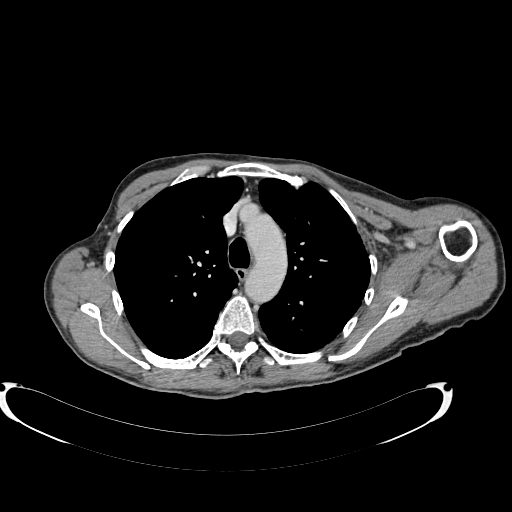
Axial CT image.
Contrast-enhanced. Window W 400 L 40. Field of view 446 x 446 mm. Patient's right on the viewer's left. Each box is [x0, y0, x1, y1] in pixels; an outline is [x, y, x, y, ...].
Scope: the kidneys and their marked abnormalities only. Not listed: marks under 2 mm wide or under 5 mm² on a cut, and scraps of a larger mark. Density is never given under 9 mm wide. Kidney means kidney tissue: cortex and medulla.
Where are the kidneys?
The slice lies above the level of the kidneys, by roughly 21 cm; no kidney tissue is cut.
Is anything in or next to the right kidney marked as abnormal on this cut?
No.
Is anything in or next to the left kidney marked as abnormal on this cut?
No.